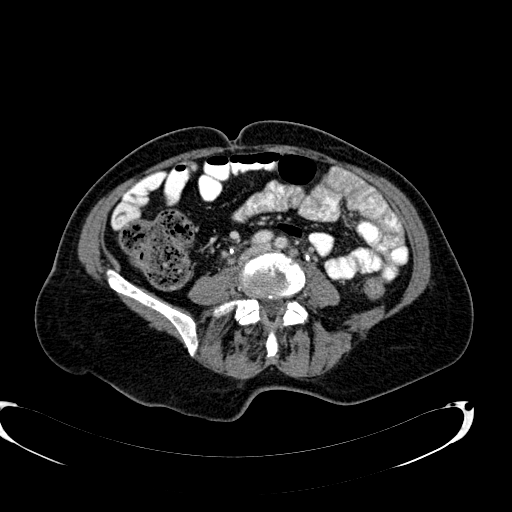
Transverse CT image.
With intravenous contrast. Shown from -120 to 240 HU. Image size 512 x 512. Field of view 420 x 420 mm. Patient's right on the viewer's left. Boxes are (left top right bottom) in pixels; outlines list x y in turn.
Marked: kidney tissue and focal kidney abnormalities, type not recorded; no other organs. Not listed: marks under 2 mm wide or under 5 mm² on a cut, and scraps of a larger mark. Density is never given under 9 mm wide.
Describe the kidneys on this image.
The slice lies below the level of the kidneys, by roughly 3 cm; no kidney tissue is cut.